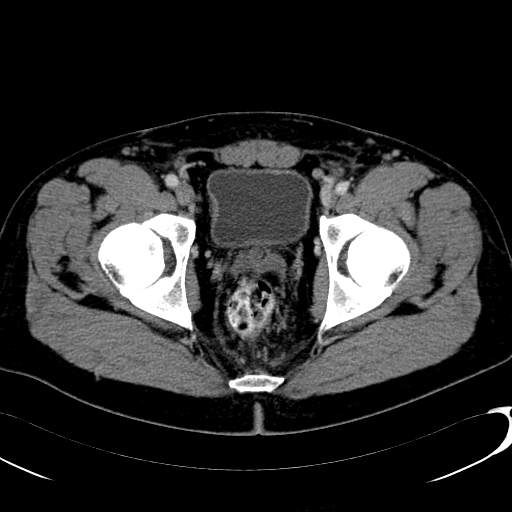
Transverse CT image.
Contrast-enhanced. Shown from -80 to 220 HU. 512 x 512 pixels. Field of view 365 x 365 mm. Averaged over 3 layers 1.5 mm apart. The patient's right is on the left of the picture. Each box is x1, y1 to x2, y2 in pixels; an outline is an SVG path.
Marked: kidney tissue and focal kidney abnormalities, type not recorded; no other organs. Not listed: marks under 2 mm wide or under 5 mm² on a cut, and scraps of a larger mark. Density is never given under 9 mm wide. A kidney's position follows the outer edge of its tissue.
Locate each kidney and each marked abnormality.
This slice is roughly 18 cm below the level of the kidneys and shows no kidney.